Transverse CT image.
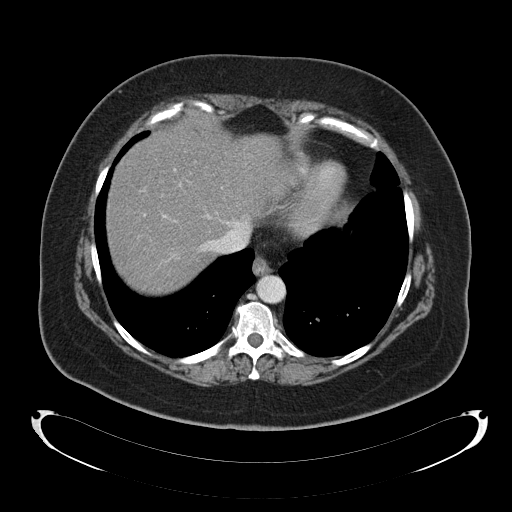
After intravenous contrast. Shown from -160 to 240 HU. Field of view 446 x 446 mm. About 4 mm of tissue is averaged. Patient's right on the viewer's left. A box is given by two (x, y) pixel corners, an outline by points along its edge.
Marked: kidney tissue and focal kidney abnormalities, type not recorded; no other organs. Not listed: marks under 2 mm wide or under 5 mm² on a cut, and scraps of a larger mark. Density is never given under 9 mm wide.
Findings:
No kidney is on this slice, which lies about 7 cm above the level of the kidneys.